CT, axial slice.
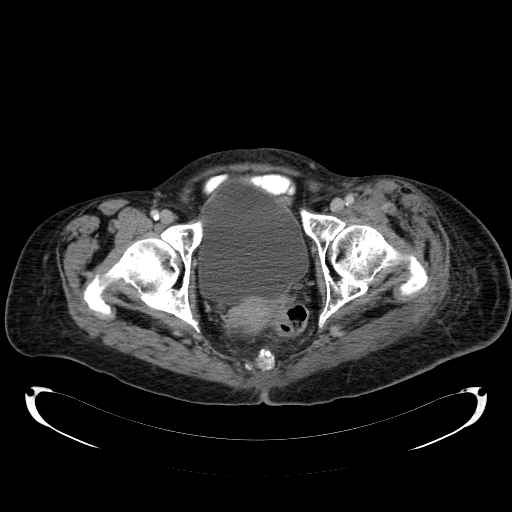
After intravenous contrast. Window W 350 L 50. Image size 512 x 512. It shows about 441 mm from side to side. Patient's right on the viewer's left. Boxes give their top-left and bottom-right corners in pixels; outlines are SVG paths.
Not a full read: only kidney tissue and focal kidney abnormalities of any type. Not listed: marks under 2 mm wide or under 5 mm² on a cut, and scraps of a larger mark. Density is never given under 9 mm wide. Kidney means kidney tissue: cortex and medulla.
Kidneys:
The slice lies below the level of the kidneys, by roughly 11 cm; no kidney tissue is cut.